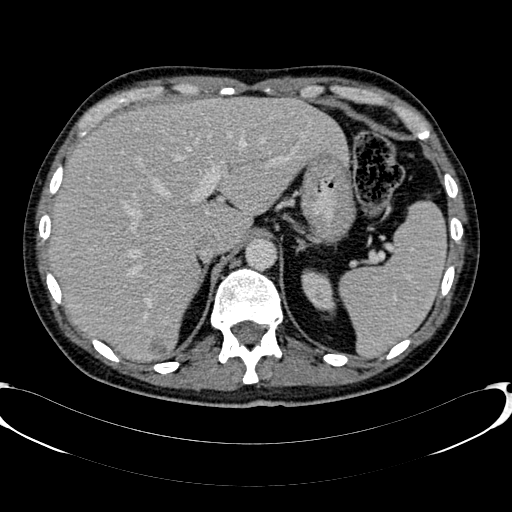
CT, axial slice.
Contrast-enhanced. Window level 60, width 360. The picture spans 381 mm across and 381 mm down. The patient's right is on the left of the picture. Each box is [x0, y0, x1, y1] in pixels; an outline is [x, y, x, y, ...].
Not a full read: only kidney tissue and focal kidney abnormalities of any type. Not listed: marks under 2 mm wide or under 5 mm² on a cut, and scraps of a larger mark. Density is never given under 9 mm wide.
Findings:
The right kidney is not seen on this cut. The left renal parenchyma is at [300, 269, 337, 314]; the slice crosses its upper third.
No focal abnormality is marked in the left kidney on this image.